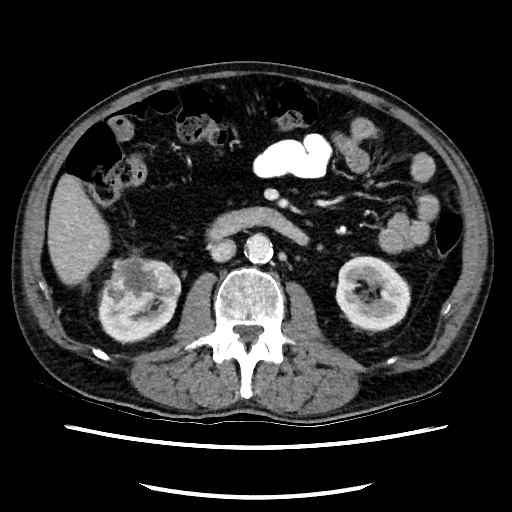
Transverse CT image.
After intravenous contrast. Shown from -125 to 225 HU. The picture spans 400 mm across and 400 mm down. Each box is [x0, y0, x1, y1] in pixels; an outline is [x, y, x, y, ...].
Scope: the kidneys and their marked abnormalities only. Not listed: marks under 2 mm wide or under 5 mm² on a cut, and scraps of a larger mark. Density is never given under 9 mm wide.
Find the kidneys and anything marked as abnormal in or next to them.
Right kidney tissue: outline [137, 259, 150, 259, 168, 266, 172, 273, 175, 276, 177, 276, 180, 280, 181, 292, 177, 299, 177, 304, 175, 306, 173, 315, 168, 323, 157, 330, 156, 332, 143, 339, 122, 341, 110, 336, 102, 324, 100, 318, 100, 306, 102, 297, 106, 285, 112, 277, 112, 273, 114, 275, 114, 274, 114, 266, 117, 261, 124, 260, 118, 266, 118, 267, 125, 277, 125, 289, 121, 291, 113, 290, 110, 288, 108, 290, 108, 294, 114, 298, 116, 302, 117, 302, 121, 298, 123, 295, 122, 293, 125, 290, 130, 292, 132, 291, 136, 297, 139, 297, 143, 292, 152, 291, 156, 295, 168, 296, 171, 295, 175, 289, 173, 286, 168, 290, 156, 286, 155, 281, 157, 279, 155, 276, 151, 272, 145, 271, 142, 268, 141, 263]. Left kidney [334, 254, 413, 332].
Abnormality of the right kidney, anterior part, 52 x 31 mm, outline [126, 261, 141, 262, 142, 267, 146, 271, 150, 271, 155, 275, 157, 280, 155, 282, 157, 286, 167, 290, 174, 286, 174, 293, 169, 296, 161, 296, 155, 295, 151, 291, 144, 292, 140, 297, 135, 297, 131, 291, 130, 292, 126, 290, 122, 294, 123, 296, 121, 299, 118, 302, 115, 302, 114, 299, 108, 295, 108, 289, 112, 288, 114, 290, 120, 291, 125, 288, 125, 278, 118, 268, 118, 265]; mean about 30 HU, lower than the kidney tissue beside it (about 125 HU).
No abnormality is recorded in the left kidney on this cut.